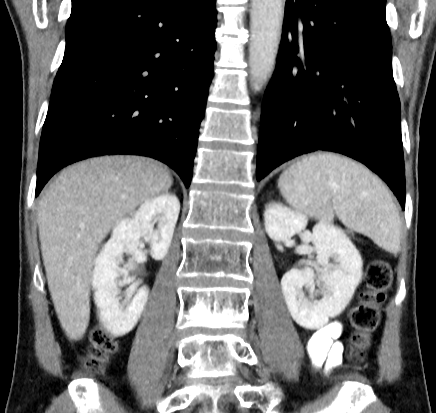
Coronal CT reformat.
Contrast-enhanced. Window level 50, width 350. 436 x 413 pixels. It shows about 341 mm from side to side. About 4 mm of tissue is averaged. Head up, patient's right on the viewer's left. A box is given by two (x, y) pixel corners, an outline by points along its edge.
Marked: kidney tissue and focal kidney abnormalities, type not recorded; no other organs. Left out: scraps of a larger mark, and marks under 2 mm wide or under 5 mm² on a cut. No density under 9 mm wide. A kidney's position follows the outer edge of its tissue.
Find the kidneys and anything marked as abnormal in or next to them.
The right renal parenchyma is at (90, 193)-(182, 337). Left kidney tissue: in two parts, outline (270, 206) (284, 206) (291, 210) (301, 213) (306, 220) (304, 228) (290, 238) (283, 241) (273, 239) (269, 236) (267, 232) (264, 217) (264, 213) and outline (323, 223) (329, 224) (340, 230) (352, 243) (363, 261) (362, 276) (353, 291) (348, 304) (338, 315) (336, 317) (329, 318) (325, 324) (311, 329) (299, 324) (294, 319) (281, 289) (281, 280) (291, 270) (311, 270) (313, 271) (313, 278) (311, 282) (303, 289) (304, 296) (311, 302) (317, 302) (324, 297) (319, 294) (325, 286) (319, 279) (325, 274) (325, 269) (317, 261) (319, 255) (315, 252) (315, 248) (312, 241) (313, 227).
No abnormality is recorded in either kidney on this cut.